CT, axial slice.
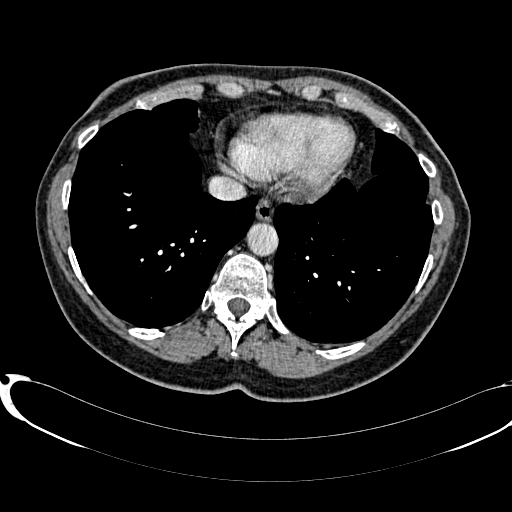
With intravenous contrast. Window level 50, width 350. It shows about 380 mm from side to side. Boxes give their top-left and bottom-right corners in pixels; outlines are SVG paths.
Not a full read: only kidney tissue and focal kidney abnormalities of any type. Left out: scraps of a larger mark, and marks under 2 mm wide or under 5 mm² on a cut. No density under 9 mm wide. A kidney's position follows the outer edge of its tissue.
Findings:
No kidney is on this slice, which lies roughly 8 cm above the level of the kidneys.